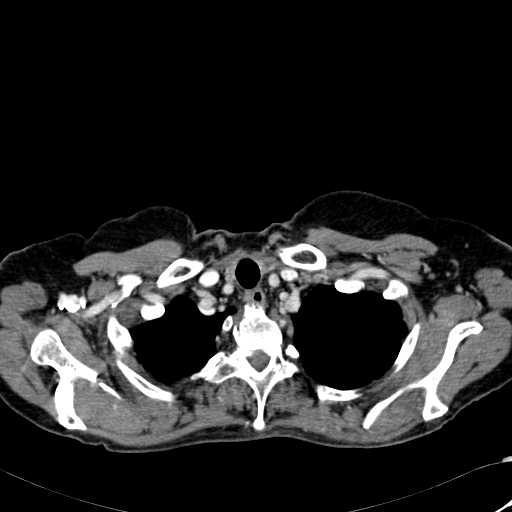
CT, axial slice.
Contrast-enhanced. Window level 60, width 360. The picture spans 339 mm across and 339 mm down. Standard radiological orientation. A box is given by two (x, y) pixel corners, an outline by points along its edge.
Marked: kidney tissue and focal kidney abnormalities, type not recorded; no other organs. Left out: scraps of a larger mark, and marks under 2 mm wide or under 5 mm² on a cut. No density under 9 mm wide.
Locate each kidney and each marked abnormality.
The slice lies above the level of the kidney, by roughly 25 cm; no kidney tissue is cut.